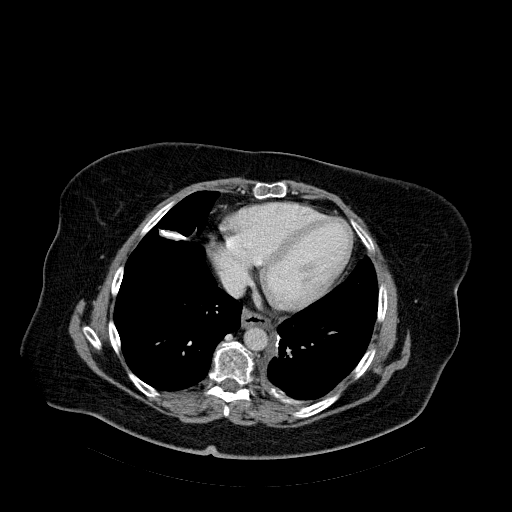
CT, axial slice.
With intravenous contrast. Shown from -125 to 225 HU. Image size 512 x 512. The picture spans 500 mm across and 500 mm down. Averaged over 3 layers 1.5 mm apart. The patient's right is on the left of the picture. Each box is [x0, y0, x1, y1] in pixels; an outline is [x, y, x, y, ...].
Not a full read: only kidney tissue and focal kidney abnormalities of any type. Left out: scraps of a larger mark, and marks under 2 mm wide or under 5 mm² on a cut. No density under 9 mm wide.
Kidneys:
The slice lies above the level of the kidneys, by about 9 cm; no kidney tissue is cut.